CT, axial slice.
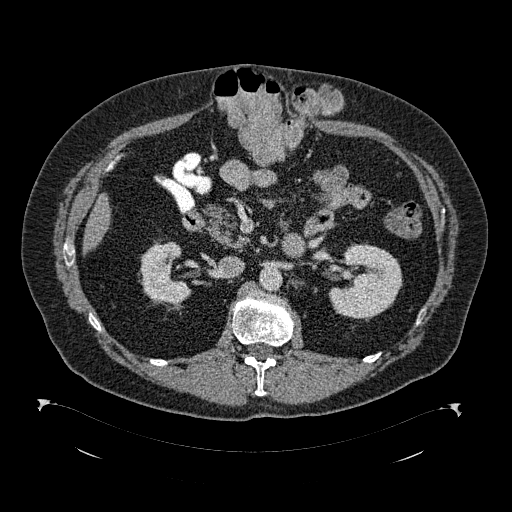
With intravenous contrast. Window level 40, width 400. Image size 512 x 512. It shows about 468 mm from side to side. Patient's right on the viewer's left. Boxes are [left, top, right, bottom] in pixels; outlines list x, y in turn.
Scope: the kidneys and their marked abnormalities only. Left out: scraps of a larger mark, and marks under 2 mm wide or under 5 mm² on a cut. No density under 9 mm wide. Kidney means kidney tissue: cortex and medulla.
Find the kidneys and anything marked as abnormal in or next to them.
The right renal parenchyma is at [139, 241, 191, 306]; the slice crosses its mid portion. Left kidney tissue: [327, 243, 403, 321], cut through its mid portion.
No focal lesion is recorded in either kidney on this cut.